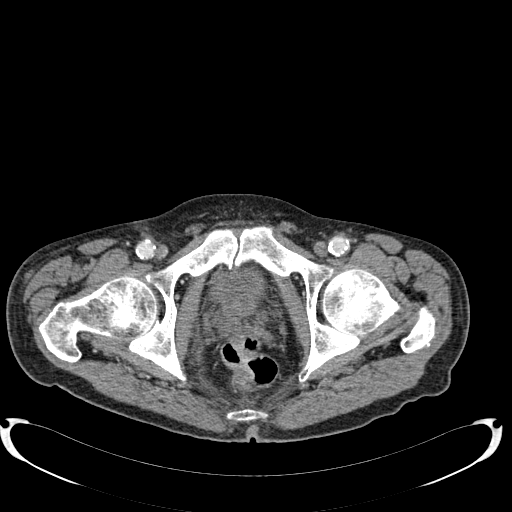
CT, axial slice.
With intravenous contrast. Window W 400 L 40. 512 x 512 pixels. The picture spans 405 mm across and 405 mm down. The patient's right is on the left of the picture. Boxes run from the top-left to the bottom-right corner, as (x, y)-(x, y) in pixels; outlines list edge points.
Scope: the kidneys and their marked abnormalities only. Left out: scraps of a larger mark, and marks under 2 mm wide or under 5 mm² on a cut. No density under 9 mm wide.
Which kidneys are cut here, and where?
This slice is roughly 16 cm below the level of the kidney and shows no kidney.
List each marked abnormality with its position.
None.